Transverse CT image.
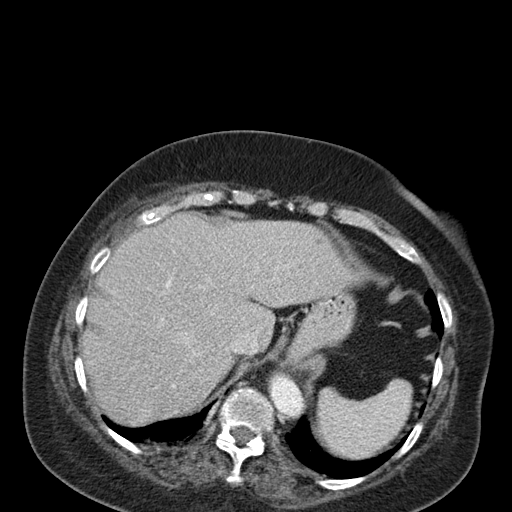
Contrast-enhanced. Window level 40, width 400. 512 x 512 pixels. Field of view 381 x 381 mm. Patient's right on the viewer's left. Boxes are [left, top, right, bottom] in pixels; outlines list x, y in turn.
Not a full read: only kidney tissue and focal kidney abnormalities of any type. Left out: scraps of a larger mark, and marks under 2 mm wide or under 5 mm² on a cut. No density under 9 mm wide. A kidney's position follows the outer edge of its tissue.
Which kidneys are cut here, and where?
This slice is less than 3 cm above the level of the kidneys and shows no kidney.
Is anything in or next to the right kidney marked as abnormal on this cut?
No.
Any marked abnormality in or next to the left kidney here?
No.